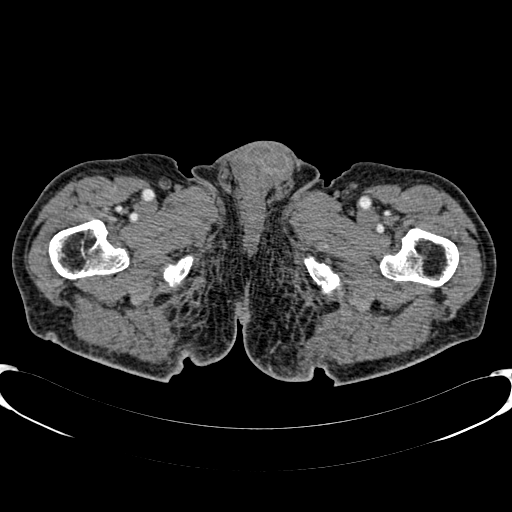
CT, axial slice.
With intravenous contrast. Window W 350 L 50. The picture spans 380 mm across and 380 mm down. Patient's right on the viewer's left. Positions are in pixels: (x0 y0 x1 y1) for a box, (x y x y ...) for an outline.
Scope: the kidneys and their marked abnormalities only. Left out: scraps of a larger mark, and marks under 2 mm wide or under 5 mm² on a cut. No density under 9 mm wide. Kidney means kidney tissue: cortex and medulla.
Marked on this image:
The slice lies below the level of the kidneys, by roughly 27 cm; no kidney tissue is cut.